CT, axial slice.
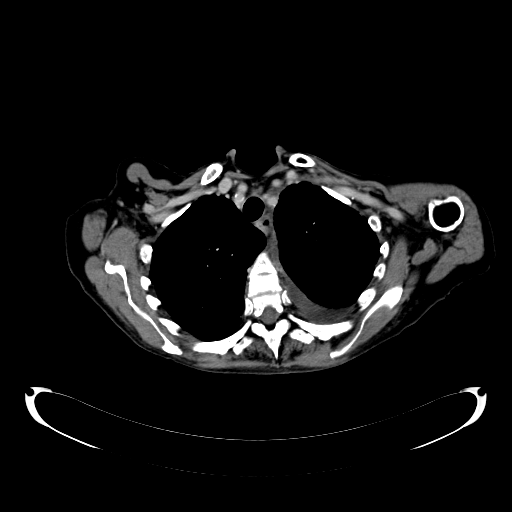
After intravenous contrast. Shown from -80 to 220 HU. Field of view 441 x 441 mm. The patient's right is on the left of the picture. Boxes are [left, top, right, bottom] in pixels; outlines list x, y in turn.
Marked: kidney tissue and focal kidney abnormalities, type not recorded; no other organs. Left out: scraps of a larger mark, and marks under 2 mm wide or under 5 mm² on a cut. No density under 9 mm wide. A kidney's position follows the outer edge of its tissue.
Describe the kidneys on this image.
No kidney is on this slice, which lies about 18 cm above the level of the kidneys.